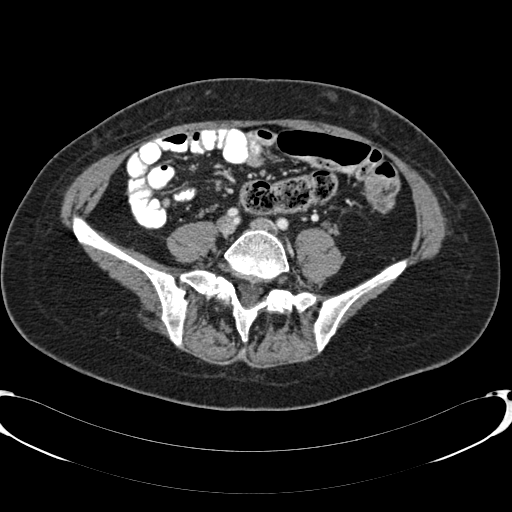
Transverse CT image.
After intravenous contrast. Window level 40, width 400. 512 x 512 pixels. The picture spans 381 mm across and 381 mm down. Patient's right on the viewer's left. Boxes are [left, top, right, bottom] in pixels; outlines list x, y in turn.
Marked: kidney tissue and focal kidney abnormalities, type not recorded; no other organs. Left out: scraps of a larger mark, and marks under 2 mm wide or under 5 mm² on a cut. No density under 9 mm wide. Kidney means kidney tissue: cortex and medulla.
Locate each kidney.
The slice lies below the level of the kidneys, by about 4 cm; no kidney tissue is cut.
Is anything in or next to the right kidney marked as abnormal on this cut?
No.
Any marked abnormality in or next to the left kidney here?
No.